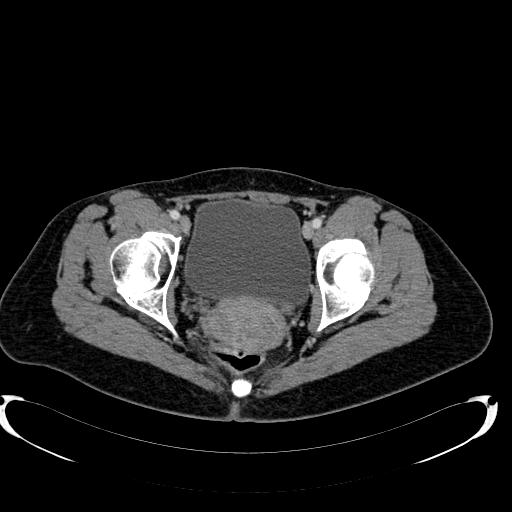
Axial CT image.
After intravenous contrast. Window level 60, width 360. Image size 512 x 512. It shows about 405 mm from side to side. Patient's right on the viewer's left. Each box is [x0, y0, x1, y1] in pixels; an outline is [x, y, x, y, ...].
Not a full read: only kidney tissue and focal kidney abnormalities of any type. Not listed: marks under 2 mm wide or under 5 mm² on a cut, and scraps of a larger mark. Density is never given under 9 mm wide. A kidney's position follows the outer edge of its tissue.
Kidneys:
This slice is about 16 cm below the level of the kidney and shows no kidney.